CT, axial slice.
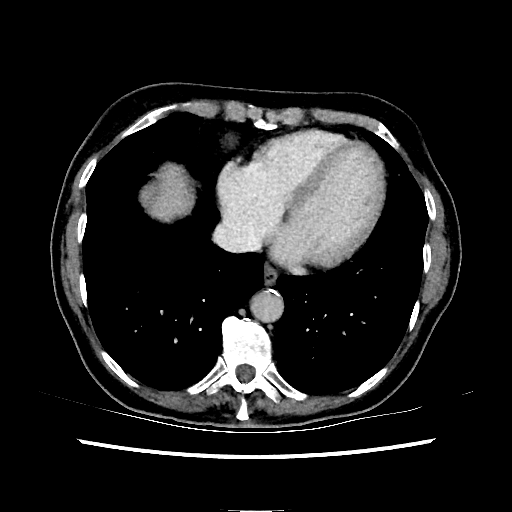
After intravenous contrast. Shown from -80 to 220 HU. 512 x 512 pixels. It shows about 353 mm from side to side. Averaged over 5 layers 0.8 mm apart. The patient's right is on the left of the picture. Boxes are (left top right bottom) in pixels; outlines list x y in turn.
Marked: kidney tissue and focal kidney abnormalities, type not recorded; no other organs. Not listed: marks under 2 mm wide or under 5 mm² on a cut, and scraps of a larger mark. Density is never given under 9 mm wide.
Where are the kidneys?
No kidney is on this slice, which lies roughly 7 cm above the level of the kidneys.
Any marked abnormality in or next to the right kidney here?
No.
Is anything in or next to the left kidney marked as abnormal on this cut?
No.